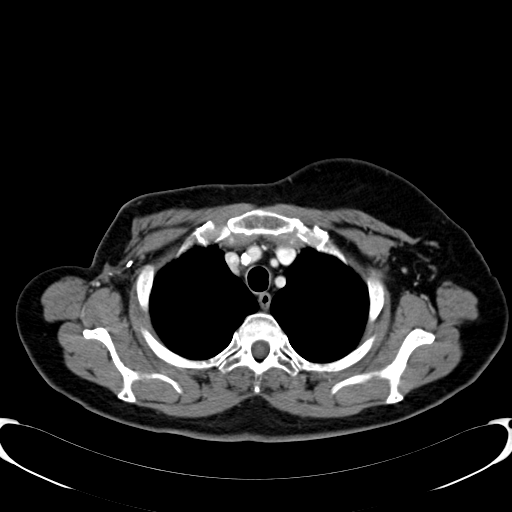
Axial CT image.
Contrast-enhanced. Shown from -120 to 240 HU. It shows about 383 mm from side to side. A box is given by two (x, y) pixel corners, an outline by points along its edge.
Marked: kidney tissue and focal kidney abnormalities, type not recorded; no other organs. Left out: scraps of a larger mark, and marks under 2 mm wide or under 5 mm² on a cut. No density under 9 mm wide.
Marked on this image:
The slice lies above the level of the kidneys, by about 23 cm; no kidney tissue is cut.